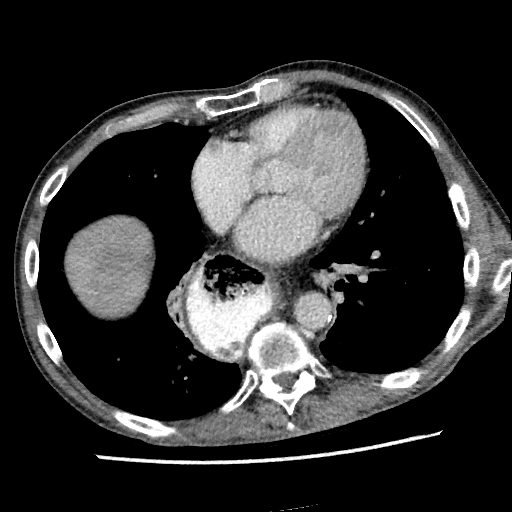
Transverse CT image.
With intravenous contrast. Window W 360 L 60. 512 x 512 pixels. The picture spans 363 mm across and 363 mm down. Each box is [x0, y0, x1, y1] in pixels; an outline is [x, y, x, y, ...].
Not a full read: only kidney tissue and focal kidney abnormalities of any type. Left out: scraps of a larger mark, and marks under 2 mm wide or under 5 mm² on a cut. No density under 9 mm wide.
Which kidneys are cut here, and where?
This slice is about 5 cm above the level of the kidneys and shows no kidney.
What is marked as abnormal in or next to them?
None.